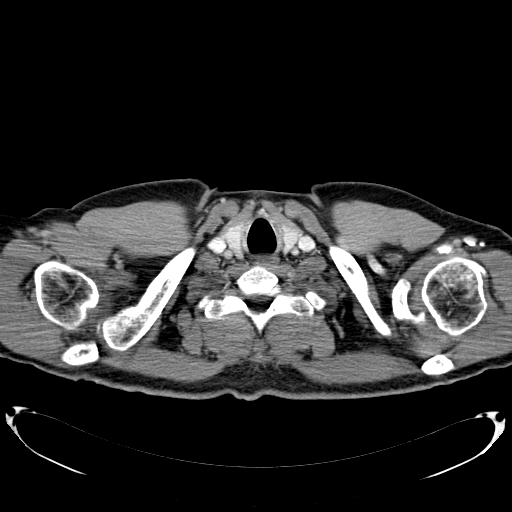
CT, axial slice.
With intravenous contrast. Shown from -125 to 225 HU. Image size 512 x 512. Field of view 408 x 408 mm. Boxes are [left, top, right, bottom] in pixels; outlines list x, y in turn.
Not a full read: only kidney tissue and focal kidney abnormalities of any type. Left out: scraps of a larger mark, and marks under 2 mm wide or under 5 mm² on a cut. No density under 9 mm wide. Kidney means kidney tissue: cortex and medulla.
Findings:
The slice lies above the level of the kidneys, by roughly 32 cm; no kidney tissue is cut.